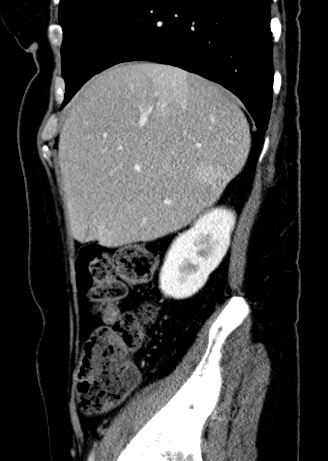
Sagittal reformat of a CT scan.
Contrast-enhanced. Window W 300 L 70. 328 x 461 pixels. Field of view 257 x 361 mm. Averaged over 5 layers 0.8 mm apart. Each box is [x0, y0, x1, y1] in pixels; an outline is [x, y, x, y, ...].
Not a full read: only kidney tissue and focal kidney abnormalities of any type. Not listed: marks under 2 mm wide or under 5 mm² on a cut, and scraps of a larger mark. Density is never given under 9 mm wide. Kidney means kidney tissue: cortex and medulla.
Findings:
Right kidney [159, 206, 237, 300].
No focal abnormality is marked in the right kidney on this image.